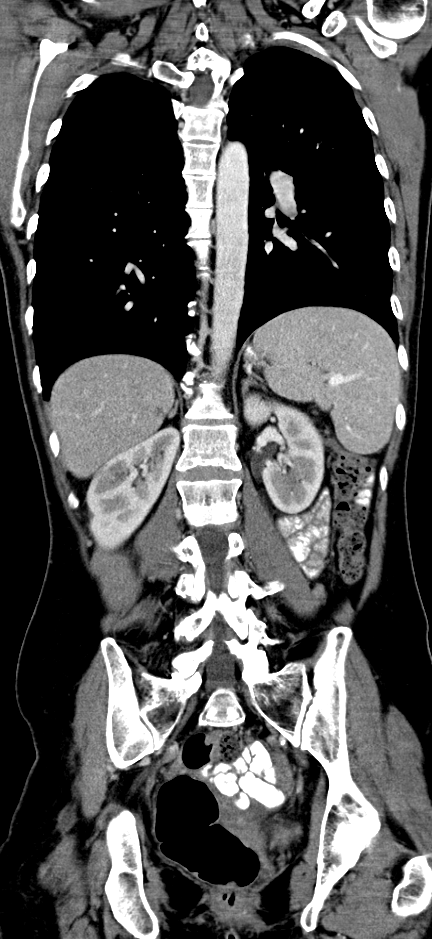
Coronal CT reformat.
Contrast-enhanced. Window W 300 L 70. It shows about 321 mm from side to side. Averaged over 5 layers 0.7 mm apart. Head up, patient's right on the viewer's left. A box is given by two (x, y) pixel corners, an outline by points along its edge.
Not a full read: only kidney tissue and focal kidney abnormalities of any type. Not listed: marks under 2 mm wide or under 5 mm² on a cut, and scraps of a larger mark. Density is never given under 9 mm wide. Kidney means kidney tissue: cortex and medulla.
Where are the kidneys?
Right kidney tissue: outline (166, 427) (173, 427) (179, 433) (180, 440) (174, 461) (171, 466) (170, 473) (159, 496) (141, 524) (121, 545) (111, 549) (102, 548) (95, 540) (90, 529) (91, 515) (89, 511) (89, 505) (87, 502) (87, 491) (94, 476) (96, 474) (99, 474) (100, 476) (97, 485) (97, 488) (100, 491) (120, 481) (127, 471) (126, 466) (122, 462) (120, 462) (109, 469) (102, 469) (105, 462) (113, 456) (134, 446). Left kidney (242, 393)-(326, 515).
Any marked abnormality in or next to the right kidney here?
Yes. Lesion of the right kidney, lateral interpolar region, 2.8 x 1.6 cm, outline (118, 462) (125, 463) (128, 468) (128, 472) (124, 476) (124, 478) (115, 485) (105, 490) (99, 491) (97, 489) (97, 484) (100, 478) (99, 476) (100, 469) (110, 468); mean about 75 HU, lower than the kidney tissue beside it (about 140 HU).
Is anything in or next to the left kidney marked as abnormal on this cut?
No. The left kidney shows no marked lesion here.